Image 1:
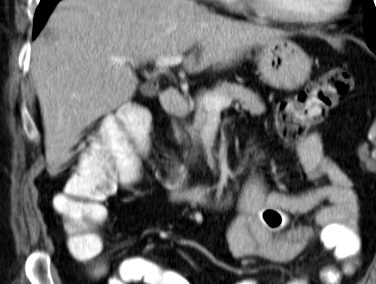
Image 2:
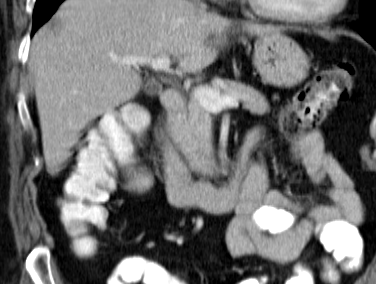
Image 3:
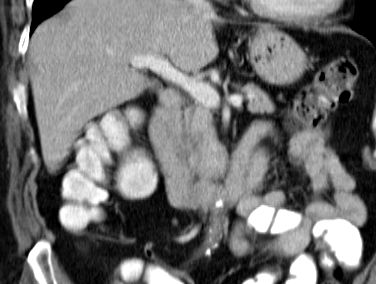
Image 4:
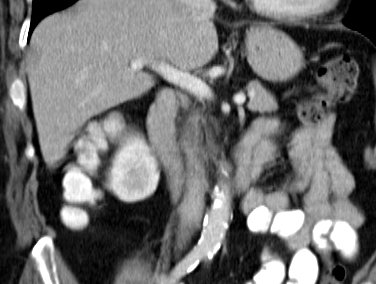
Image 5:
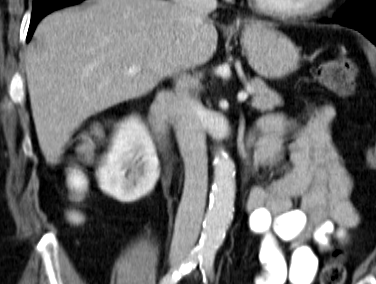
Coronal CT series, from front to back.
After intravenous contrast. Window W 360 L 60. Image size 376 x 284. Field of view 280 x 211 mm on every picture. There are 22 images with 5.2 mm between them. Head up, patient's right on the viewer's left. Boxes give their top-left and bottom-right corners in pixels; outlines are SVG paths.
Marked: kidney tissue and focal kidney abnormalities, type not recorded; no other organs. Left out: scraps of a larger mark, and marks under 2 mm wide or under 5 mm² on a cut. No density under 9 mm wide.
Right kidney: first seen on image 2. Image 5: right kidney x1=96 y1=115 x2=161 y2=205. Images 1 to 5: no abnormality recorded.
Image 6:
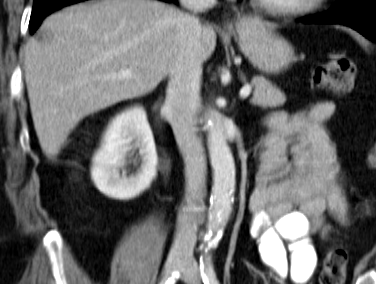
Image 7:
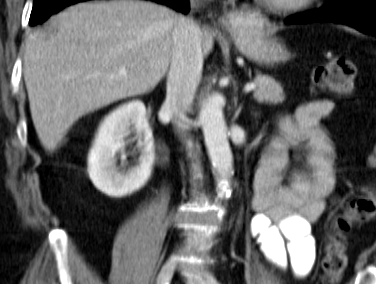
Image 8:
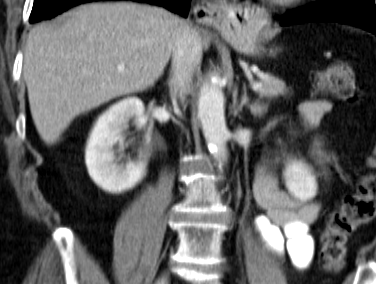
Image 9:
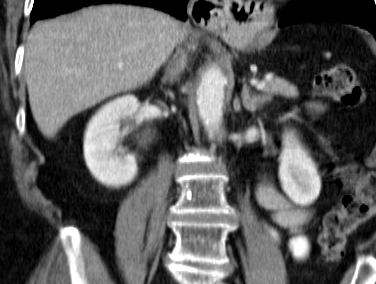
Left kidney: first seen on image 8. On image 9, right kidney x1=82 y1=93 x2=141 y2=189 and left kidney x1=277 y1=131 x2=323 y2=209. Images 6 to 9: no abnormality recorded.
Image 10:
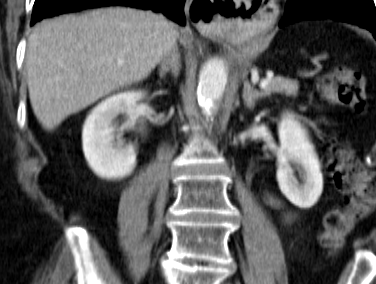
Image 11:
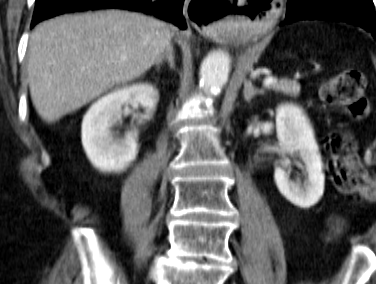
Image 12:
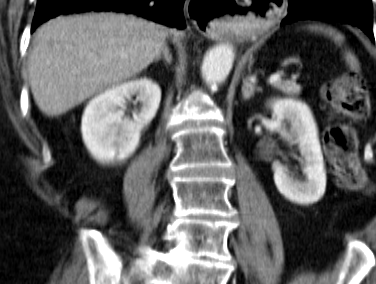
On image 11, right kidney x1=80 y1=82 x2=157 y2=174 and left kidney x1=273 y1=102 x2=327 y2=211. Images 10 to 12: no abnormality recorded.
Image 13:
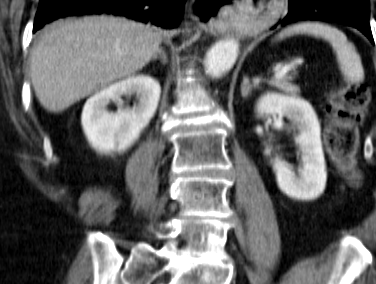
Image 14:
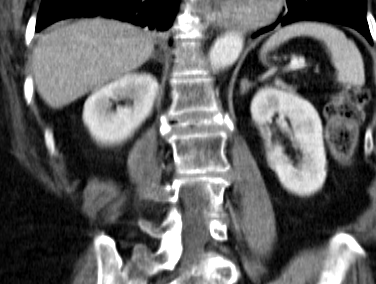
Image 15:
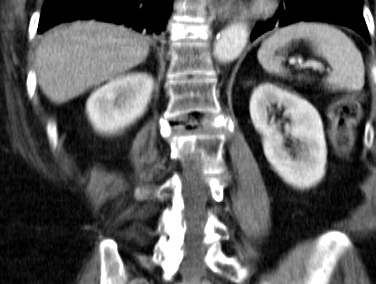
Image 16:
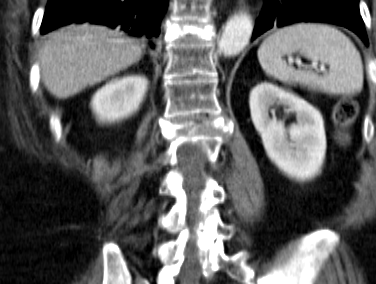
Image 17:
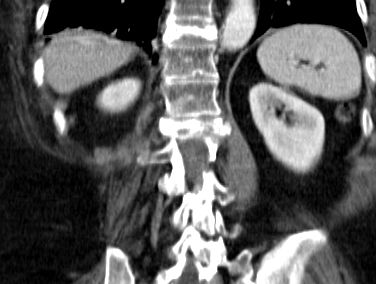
On image 17, right kidney x1=97 y1=76 x2=143 y2=115 and left kidney x1=247 y1=80 x2=327 y2=173. No abnormality is marked on images 13 to 17.
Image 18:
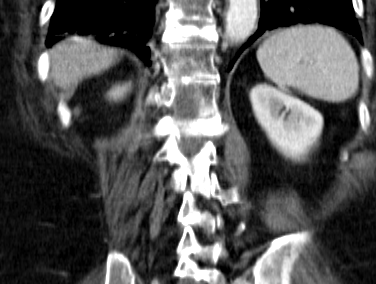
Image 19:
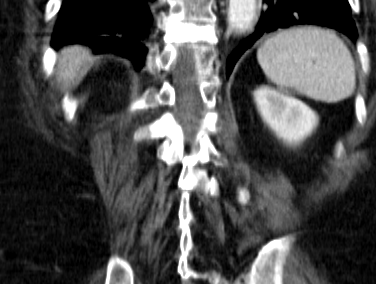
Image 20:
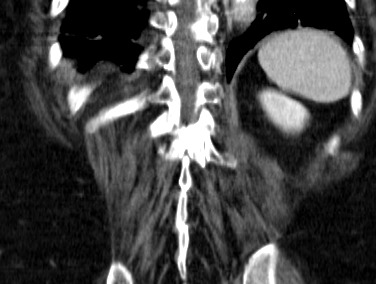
On image 19, left kidney x1=252 y1=84 x2=320 y2=147. No abnormality is marked on images 18 to 20. Right kidney: last seen on image 18.
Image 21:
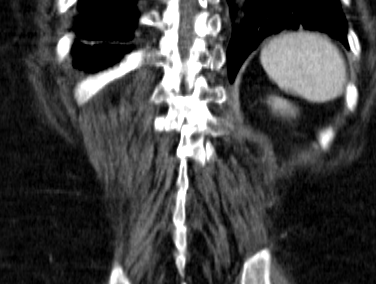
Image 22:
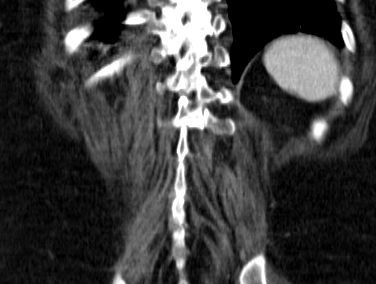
No abnormality is marked on images 21 to 22. Left kidney: last seen on image 21.
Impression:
Right kidney: about 11.5 cm long, about 140 mL of kidney tissue, no marked abnormalities.
Left kidney: about 11 cm long, about 120 mL of kidney tissue, no marked abnormalities.